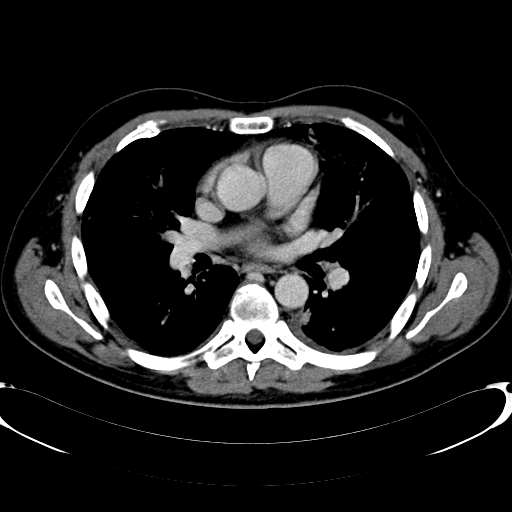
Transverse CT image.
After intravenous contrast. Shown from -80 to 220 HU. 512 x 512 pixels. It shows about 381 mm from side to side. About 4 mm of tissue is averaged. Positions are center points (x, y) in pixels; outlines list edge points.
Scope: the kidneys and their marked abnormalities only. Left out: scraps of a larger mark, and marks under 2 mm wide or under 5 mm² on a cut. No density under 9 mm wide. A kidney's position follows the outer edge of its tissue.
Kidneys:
No kidney is on this slice, which lies about 12 cm above the level of the kidneys.